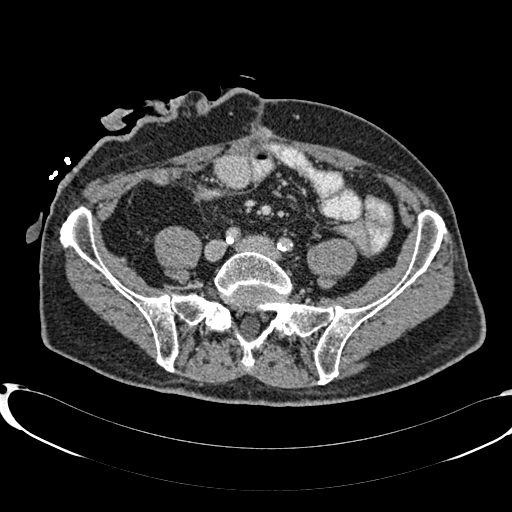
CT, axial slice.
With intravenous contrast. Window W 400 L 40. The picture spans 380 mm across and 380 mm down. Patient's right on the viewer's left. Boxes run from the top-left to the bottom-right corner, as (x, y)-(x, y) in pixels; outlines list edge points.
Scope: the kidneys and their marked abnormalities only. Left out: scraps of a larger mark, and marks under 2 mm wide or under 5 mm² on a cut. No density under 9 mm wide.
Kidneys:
The slice lies below the level of the kidney, by about 3 cm; no kidney tissue is cut.